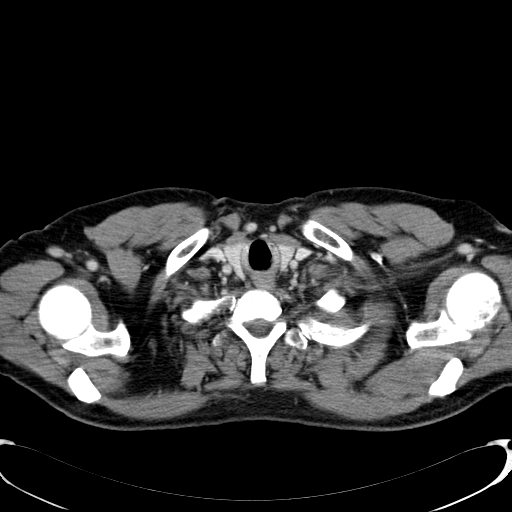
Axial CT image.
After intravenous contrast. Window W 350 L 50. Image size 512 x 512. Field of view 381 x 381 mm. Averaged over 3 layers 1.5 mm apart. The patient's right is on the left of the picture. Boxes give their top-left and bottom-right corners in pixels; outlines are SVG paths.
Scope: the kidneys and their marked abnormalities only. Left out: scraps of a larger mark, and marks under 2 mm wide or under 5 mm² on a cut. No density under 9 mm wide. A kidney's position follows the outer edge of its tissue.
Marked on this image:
This slice is about 29 cm above the level of the kidneys and shows no kidney.